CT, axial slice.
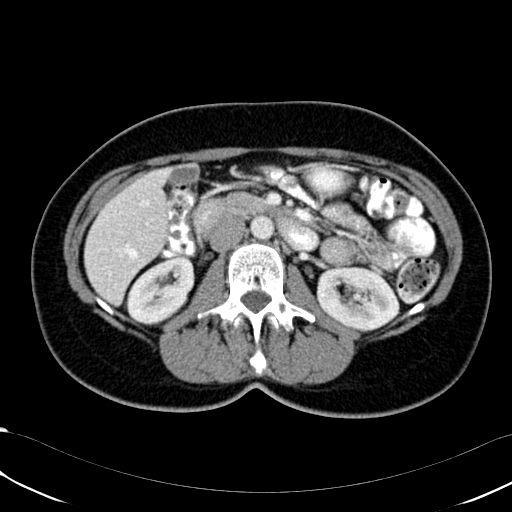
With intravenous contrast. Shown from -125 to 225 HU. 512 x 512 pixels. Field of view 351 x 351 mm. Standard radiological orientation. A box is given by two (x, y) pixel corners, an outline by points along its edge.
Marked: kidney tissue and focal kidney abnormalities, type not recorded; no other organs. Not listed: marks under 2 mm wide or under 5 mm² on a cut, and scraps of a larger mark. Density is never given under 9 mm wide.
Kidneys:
The right renal parenchyma is at (126, 256)-(196, 326). Left kidney (316, 266)-(401, 333).
No focal abnormality is recorded in either kidney on this cut.